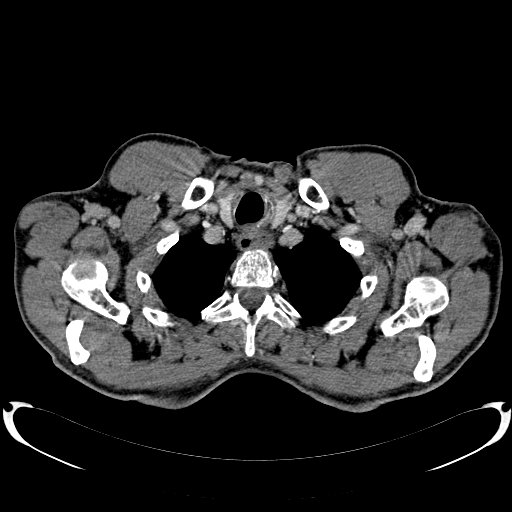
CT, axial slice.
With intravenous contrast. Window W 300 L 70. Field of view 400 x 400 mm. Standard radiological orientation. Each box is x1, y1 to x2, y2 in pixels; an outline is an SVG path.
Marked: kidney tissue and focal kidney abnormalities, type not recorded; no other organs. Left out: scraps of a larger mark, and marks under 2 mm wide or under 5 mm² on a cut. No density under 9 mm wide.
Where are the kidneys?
This slice is roughly 20 cm above the level of the kidneys and shows no kidney.
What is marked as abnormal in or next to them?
None.